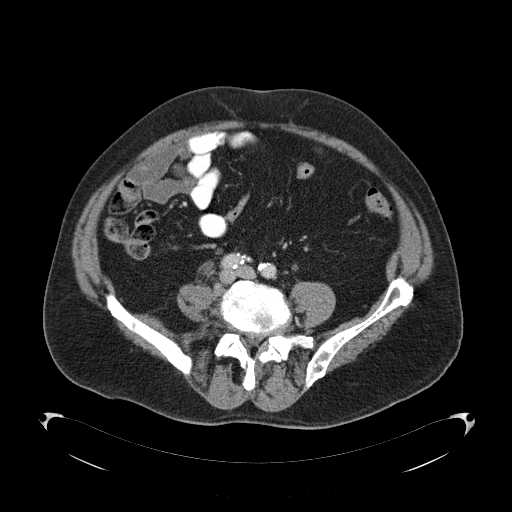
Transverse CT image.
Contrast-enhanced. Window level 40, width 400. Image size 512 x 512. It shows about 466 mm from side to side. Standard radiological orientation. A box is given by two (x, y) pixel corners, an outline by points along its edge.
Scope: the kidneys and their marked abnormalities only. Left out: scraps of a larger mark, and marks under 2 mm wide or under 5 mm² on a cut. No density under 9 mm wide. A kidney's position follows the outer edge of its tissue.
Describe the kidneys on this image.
The slice lies below the level of the kidneys, by about 7 cm; no kidney tissue is cut.